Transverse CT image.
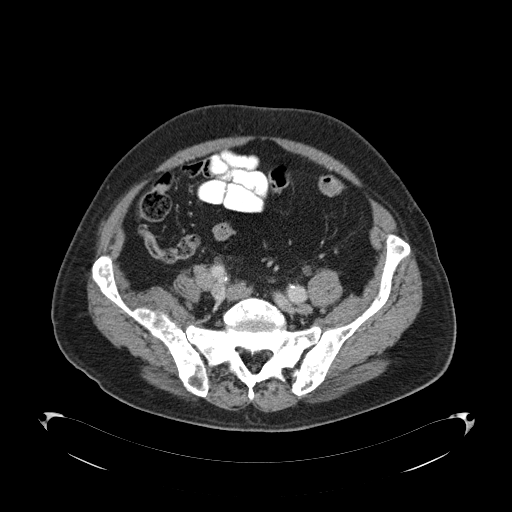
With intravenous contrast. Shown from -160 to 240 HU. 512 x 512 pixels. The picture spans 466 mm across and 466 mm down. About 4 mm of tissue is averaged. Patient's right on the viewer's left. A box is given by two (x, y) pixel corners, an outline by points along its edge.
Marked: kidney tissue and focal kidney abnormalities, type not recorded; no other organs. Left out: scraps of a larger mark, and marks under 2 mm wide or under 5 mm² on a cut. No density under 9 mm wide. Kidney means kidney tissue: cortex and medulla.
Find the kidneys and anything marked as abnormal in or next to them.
This slice is roughly 10 cm below the level of the kidneys and shows no kidney.